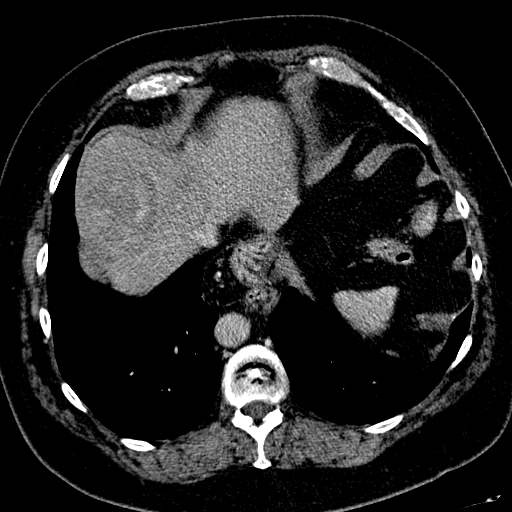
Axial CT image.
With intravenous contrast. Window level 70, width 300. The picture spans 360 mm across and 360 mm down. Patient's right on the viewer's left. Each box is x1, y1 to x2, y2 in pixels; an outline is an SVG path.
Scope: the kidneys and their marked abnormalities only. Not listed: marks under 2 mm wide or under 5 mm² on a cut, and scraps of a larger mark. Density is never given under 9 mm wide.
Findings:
This slice is roughly 5 cm above the level of the kidneys and shows no kidney.